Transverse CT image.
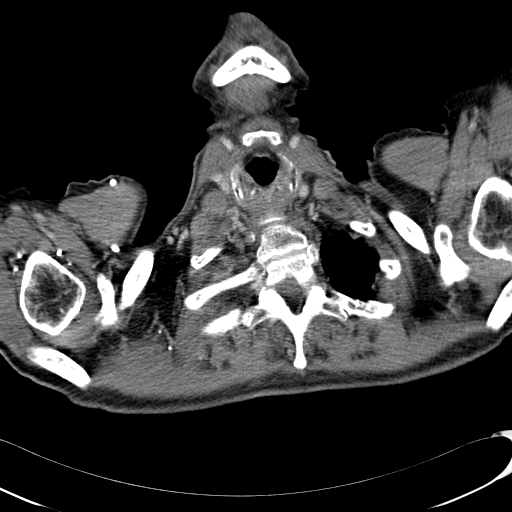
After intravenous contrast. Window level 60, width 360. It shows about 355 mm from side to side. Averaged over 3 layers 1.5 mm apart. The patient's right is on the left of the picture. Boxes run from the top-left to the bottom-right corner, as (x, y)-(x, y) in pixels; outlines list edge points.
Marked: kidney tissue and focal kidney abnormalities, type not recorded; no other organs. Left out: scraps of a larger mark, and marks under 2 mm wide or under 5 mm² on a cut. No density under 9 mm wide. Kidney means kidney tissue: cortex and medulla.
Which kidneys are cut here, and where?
No kidney is on this slice, which lies roughly 26 cm above the level of the kidneys.
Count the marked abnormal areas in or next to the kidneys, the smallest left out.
None.